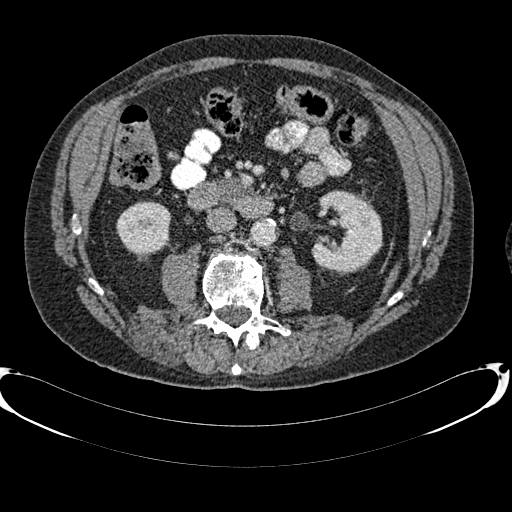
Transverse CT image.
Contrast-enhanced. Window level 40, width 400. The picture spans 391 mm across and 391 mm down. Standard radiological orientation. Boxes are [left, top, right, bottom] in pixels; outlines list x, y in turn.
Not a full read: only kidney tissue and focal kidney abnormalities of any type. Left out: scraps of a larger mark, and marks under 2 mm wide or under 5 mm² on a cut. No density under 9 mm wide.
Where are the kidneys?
The right renal parenchyma is at [116, 200, 172, 257], cut through its lower pole. The left renal parenchyma is at [311, 189, 384, 273], at the level of its mid portion.
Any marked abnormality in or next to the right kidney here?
No. No focal abnormality is marked in the right kidney on this image.
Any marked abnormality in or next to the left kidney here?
No. No focal abnormality is marked in the left kidney on this image.